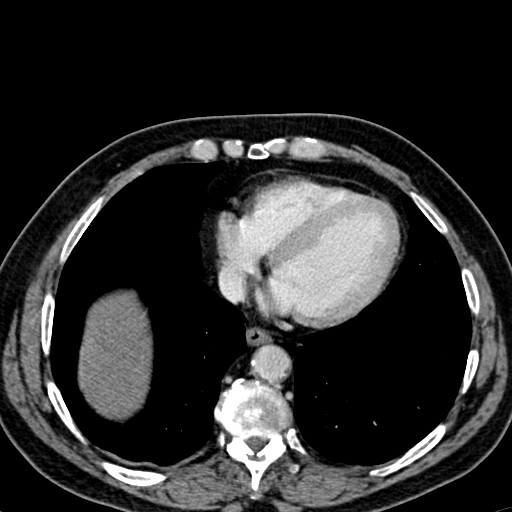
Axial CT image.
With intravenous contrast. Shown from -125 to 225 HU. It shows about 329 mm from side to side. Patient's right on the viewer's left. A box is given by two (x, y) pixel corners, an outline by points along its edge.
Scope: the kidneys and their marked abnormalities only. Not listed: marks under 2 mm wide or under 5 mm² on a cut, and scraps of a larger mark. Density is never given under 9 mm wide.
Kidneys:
No kidney is on this slice, which lies roughly 6 cm above the level of the kidneys.